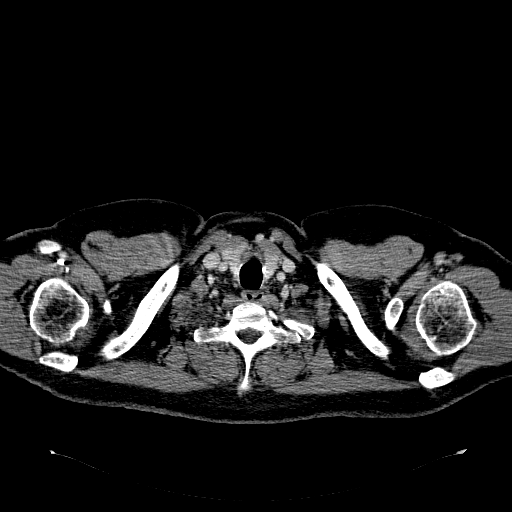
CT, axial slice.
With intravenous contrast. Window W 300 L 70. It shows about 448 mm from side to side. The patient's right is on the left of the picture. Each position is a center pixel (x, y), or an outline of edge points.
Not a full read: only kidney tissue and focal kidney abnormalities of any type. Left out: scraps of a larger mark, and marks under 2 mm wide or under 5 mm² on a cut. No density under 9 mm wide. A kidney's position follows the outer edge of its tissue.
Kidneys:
No kidney is on this slice, which lies roughly 30 cm above the level of the kidneys.